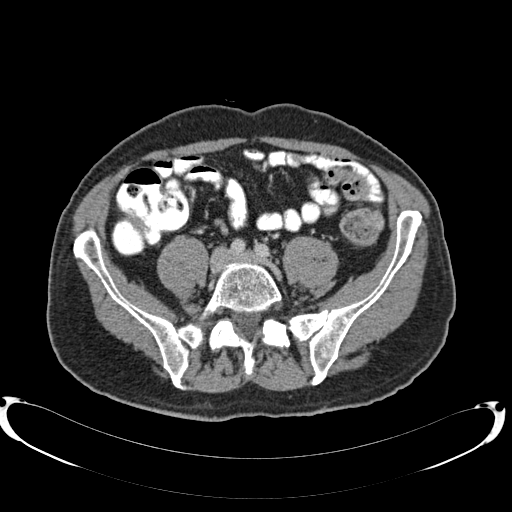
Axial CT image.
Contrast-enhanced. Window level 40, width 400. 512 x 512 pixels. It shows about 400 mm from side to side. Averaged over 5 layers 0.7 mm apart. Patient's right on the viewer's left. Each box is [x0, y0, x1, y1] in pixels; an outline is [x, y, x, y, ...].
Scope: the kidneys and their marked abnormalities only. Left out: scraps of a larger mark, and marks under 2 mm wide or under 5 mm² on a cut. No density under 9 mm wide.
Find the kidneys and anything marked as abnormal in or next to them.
No kidney is on this slice, which lies about 6 cm below the level of the kidneys.